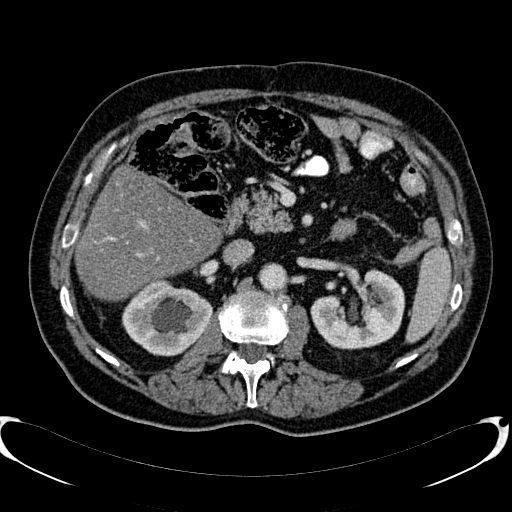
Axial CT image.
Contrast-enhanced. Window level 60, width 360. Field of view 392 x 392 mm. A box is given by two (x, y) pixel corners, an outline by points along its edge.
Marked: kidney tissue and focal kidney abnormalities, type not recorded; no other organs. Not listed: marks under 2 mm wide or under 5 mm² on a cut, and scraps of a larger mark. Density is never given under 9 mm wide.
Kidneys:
Right kidney (121, 279)-(215, 359), at the level of its upper pole. Left kidney (309, 268)-(407, 351).
No focal abnormality is marked in either kidney on this image.